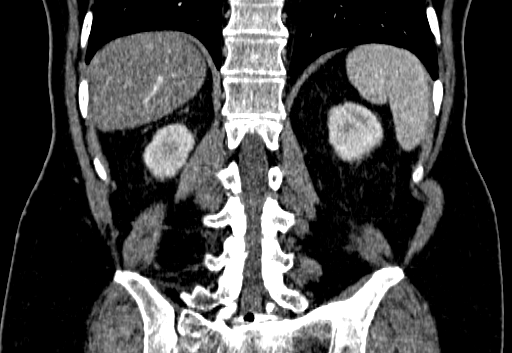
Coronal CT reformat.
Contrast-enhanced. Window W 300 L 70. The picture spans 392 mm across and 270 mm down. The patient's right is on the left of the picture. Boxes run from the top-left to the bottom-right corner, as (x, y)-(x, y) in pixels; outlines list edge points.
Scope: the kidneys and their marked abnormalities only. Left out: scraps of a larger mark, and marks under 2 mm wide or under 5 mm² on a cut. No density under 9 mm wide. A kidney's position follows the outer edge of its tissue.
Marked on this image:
The right renal parenchyma is at (143, 121)-(194, 178). Left kidney tissue: (327, 100)-(384, 161).
No focal abnormality is recorded in either kidney on this cut.